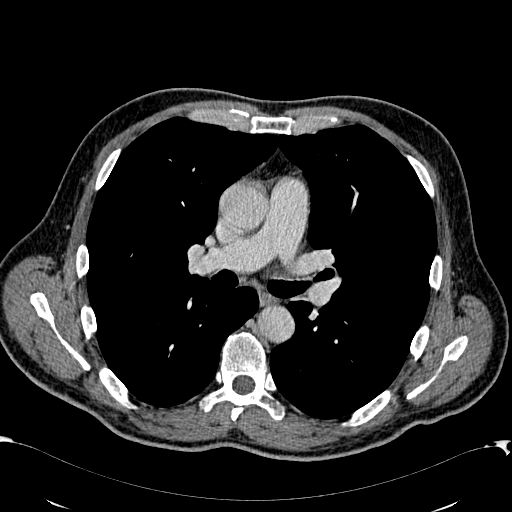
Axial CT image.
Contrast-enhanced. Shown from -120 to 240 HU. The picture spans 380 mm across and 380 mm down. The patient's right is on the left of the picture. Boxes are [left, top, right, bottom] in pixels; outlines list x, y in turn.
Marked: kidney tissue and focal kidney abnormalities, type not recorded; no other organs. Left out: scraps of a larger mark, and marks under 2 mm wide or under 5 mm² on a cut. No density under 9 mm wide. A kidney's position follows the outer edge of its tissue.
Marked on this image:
The slice lies above the level of the kidneys, by about 13 cm; no kidney tissue is cut.